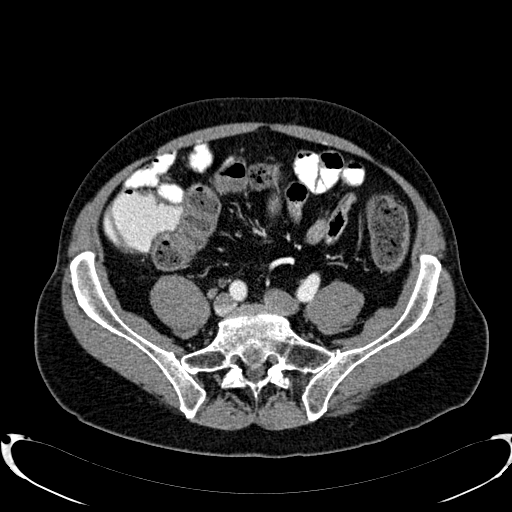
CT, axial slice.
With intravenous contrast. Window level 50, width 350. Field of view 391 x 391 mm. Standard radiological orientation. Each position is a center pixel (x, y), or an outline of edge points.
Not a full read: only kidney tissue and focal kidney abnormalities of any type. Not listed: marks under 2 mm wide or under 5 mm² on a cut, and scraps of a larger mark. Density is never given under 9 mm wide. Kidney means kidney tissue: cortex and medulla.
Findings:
This slice is roughly 6 cm below the level of the kidney and shows no kidney.